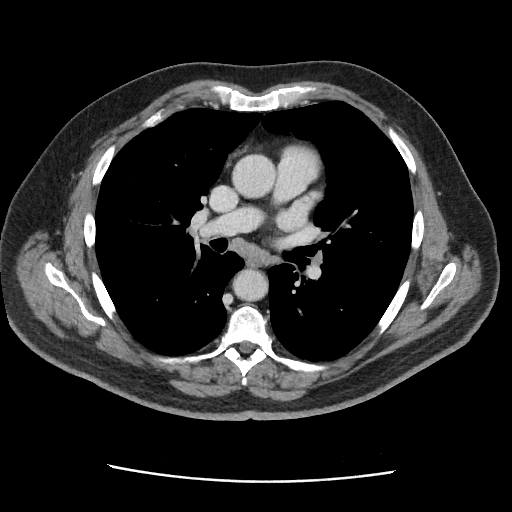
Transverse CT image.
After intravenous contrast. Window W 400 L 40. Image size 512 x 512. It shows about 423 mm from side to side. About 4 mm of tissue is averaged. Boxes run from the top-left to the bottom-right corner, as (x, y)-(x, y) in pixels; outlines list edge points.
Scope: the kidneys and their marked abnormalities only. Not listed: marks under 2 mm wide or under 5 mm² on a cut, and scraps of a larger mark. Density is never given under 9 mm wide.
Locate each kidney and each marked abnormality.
This slice is roughly 15 cm above the level of the kidneys and shows no kidney.